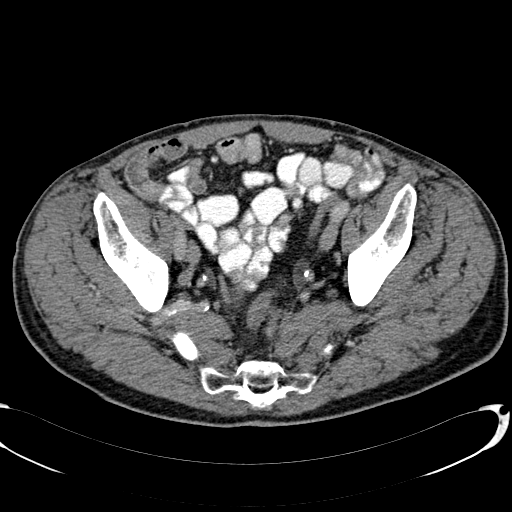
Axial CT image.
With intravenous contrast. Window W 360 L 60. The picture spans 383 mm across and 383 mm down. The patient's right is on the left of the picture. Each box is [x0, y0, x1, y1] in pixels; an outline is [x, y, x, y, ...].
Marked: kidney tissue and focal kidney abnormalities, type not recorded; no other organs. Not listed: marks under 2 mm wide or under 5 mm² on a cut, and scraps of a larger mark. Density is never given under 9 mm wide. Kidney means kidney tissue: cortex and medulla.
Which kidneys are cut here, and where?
No kidney is on this slice, which lies about 5 cm below the level of the kidneys.
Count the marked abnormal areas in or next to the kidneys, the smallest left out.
None.